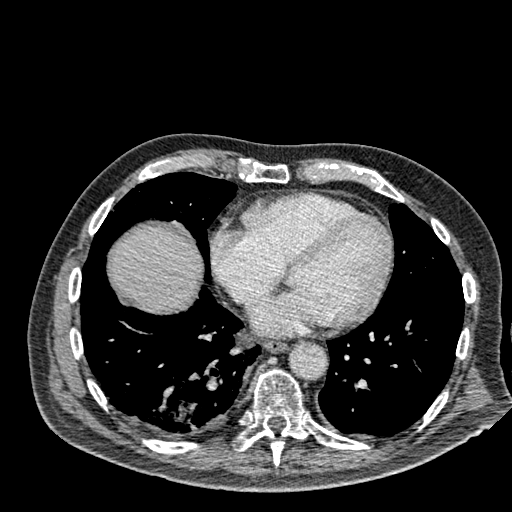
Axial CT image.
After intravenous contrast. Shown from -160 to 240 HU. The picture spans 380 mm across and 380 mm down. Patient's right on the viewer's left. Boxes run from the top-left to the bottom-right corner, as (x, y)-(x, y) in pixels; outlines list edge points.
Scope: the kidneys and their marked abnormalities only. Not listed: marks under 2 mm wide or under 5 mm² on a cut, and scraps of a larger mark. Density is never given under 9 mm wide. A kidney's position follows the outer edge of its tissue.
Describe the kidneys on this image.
The slice lies above the level of the kidney, by roughly 9 cm; no kidney tissue is cut.